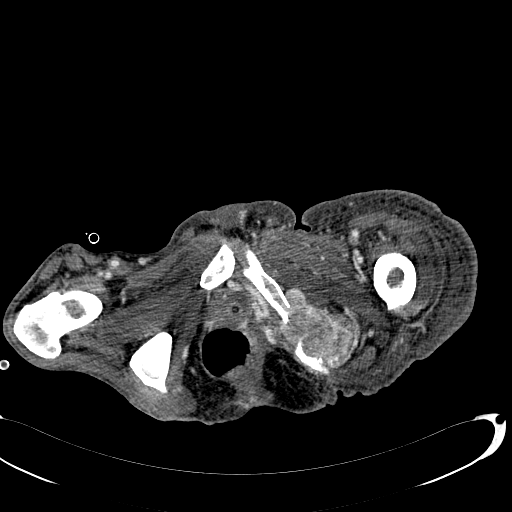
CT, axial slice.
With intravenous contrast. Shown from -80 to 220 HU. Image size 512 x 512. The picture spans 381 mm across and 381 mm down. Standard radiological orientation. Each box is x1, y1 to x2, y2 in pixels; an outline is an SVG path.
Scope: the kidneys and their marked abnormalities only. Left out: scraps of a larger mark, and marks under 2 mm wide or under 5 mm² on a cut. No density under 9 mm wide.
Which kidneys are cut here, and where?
This slice is about 16 cm below the level of the kidney and shows no kidney.
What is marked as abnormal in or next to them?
None.